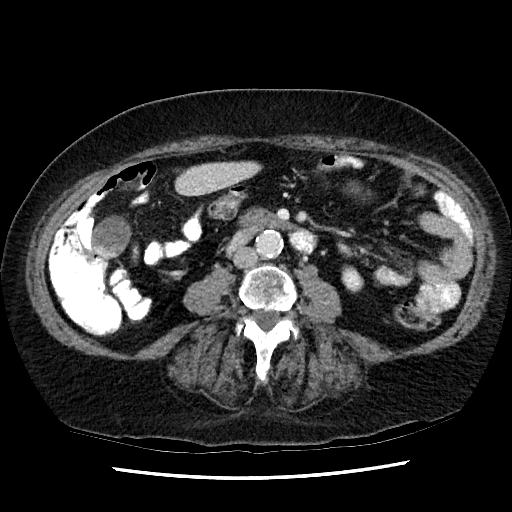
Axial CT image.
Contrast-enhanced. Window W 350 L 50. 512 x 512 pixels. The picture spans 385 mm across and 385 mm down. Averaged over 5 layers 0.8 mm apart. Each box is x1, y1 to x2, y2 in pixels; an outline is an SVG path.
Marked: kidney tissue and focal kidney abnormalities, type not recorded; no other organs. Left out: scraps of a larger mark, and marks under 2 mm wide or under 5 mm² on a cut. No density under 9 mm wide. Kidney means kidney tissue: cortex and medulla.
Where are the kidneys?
The right kidney is not seen on this cut. The left renal parenchyma is at x1=342 y1=267 x2=363 y2=293, at the level of its lower third.
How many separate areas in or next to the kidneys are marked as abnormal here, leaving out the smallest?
None.
The left kidney shows no marked lesion here.